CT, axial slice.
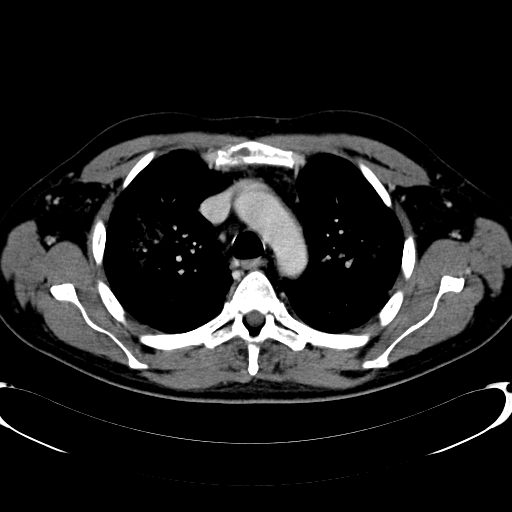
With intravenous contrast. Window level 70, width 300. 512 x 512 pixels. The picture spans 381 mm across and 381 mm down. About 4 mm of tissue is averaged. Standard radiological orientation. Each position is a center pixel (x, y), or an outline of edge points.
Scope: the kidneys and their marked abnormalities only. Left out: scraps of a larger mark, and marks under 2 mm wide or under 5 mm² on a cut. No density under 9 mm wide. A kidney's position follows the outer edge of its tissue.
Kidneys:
This slice is about 17 cm above the level of the kidneys and shows no kidney.